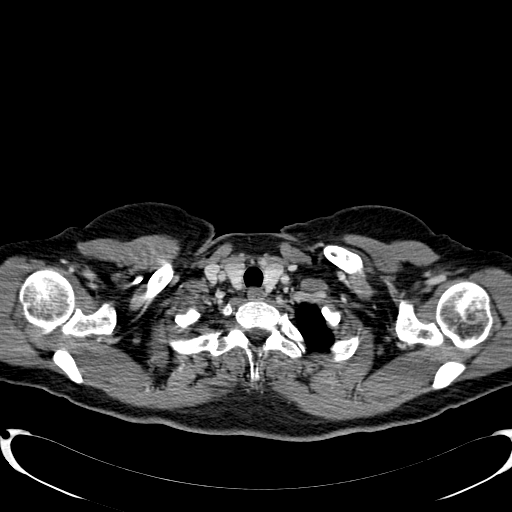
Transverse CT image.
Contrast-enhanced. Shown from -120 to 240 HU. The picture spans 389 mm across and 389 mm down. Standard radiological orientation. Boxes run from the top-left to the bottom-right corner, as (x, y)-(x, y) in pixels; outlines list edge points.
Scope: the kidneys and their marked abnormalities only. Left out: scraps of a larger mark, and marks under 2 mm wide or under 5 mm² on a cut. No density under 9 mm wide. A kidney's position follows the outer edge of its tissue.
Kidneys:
The slice lies above the level of the kidneys, by about 24 cm; no kidney tissue is cut.